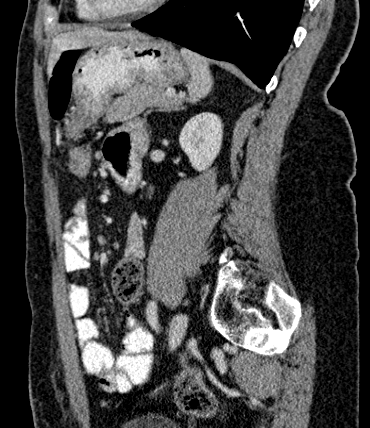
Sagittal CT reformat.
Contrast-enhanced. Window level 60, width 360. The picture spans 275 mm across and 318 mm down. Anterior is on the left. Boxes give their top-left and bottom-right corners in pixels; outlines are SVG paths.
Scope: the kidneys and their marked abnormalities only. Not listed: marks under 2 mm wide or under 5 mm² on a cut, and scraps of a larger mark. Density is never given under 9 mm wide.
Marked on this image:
The left renal parenchyma is at x1=178 y1=110 x2=225 y2=173.
The left kidney shows no marked focal abnormality here.